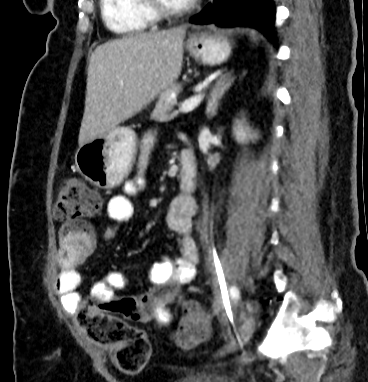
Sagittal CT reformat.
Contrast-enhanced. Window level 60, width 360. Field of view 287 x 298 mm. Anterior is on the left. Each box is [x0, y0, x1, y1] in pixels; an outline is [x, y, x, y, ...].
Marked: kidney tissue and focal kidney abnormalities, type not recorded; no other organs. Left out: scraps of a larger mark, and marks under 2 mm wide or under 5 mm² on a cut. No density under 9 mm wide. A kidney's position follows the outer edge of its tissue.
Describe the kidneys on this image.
The left renal parenchyma is at [231, 116, 258, 142].
No focal abnormality is recorded in the left kidney on this cut.